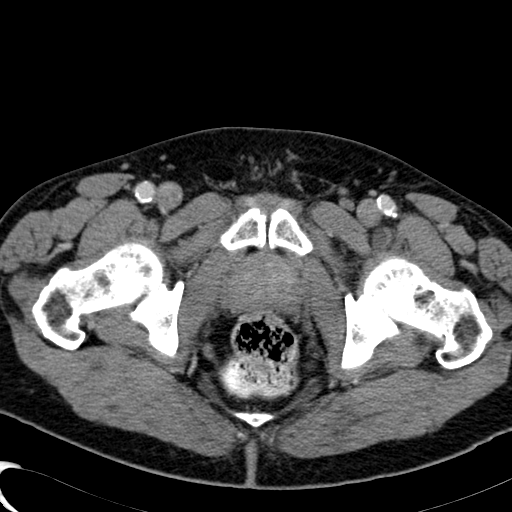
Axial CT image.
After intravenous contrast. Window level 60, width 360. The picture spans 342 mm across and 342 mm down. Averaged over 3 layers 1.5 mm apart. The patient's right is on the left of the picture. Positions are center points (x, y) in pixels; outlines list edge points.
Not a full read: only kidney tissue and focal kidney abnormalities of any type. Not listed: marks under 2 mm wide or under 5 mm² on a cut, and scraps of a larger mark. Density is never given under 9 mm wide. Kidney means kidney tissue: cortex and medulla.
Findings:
This slice is about 17 cm below the level of the kidneys and shows no kidney.